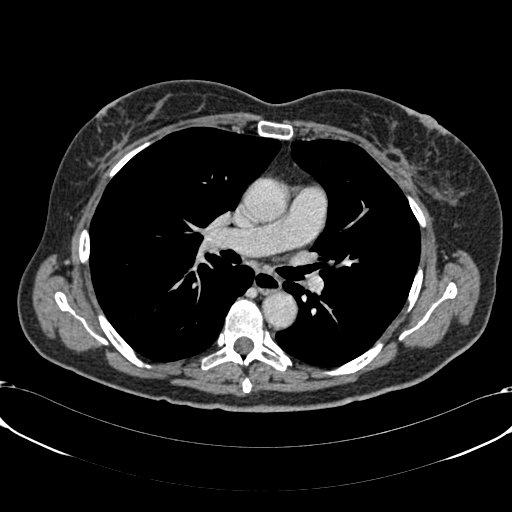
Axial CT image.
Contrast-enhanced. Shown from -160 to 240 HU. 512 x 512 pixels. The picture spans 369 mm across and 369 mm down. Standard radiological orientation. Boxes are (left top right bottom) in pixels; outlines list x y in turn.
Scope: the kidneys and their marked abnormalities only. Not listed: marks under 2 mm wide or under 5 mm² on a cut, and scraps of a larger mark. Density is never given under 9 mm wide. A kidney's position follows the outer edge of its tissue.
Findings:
The slice lies above the level of the kidneys, by roughly 14 cm; no kidney tissue is cut.